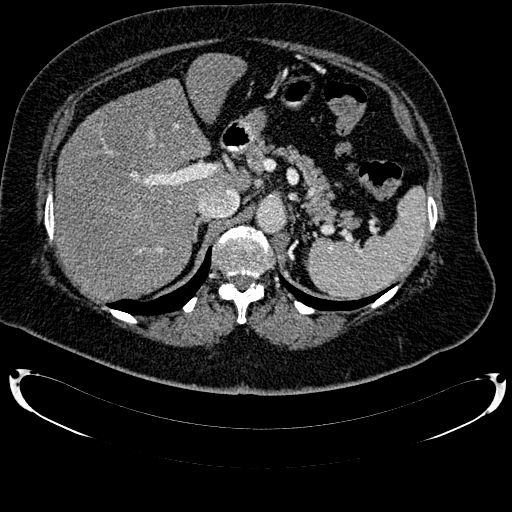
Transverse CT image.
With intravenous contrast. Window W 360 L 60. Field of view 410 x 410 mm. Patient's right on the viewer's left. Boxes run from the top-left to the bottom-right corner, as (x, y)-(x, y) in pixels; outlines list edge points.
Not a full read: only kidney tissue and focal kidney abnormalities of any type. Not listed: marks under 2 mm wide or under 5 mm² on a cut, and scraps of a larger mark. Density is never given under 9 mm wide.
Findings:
This slice is roughly 3 cm above the level of the kidney and shows no kidney.